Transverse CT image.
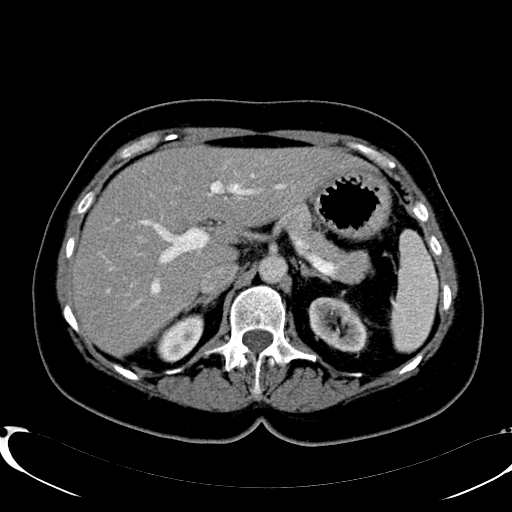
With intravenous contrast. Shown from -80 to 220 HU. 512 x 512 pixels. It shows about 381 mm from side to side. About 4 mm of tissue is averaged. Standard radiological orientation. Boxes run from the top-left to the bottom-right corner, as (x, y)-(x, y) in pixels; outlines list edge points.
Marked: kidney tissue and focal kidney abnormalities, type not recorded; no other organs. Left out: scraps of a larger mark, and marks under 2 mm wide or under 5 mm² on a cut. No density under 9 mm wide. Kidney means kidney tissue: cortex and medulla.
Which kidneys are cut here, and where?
Right kidney (157, 314)-(205, 363); the slice crosses its upper pole. Left kidney tissue: (307, 295)-(369, 354), at the level of its upper pole.
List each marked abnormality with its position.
No focal abnormality is marked in either kidney on this image.